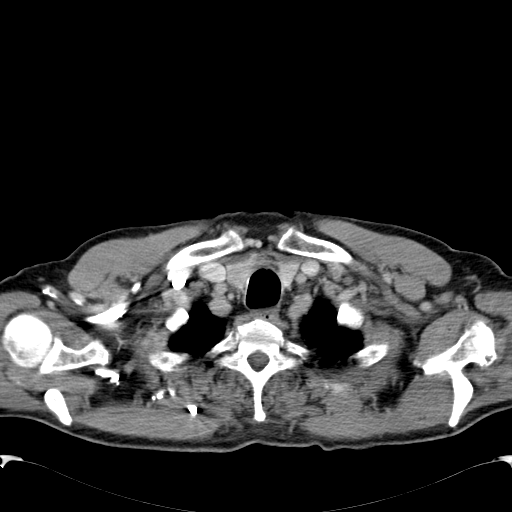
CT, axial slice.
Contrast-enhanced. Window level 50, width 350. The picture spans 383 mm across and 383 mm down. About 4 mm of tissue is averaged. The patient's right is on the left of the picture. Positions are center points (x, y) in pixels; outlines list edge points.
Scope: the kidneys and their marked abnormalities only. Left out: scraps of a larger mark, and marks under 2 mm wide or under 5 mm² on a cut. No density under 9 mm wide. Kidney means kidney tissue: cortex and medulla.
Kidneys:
The slice lies above the level of the kidneys, by about 24 cm; no kidney tissue is cut.